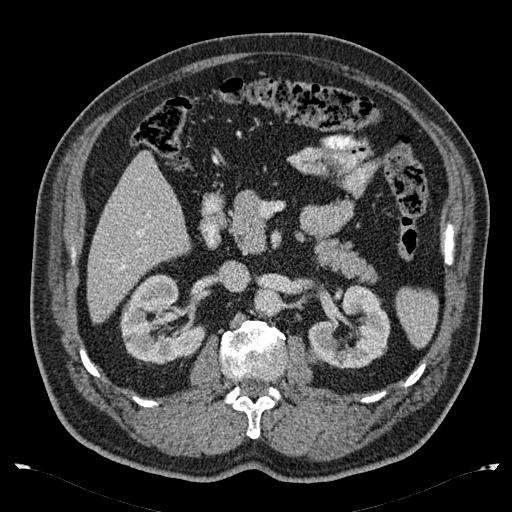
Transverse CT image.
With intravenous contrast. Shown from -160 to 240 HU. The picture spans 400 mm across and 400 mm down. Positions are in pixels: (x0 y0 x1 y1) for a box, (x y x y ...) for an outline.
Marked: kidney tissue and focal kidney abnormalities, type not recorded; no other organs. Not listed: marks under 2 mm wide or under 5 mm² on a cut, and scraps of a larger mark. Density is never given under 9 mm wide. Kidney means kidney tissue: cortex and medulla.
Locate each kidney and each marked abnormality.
Right kidney tissue: outline (155 275 163 275 173 280 178 286 179 297 177 302 169 308 157 311 153 310 146 313 145 318 152 324 150 333 151 336 156 340 161 337 178 337 187 328 197 325 204 326 206 332 205 338 202 340 201 346 193 355 181 356 176 358 174 361 167 362 166 364 156 364 155 362 140 360 139 358 131 355 128 352 125 344 129 344 131 342 133 336 131 334 127 337 123 337 122 328 121 331 121 320 123 319 124 312 127 312 129 310 129 301 131 300 133 293 142 283 144 283 147 279), at the level of its middle third. Left kidney tissue: outline (351 287 362 287 369 289 378 297 381 307 388 316 390 333 388 339 388 346 385 346 381 349 381 351 384 353 383 356 376 358 371 364 366 366 345 368 328 364 327 362 322 360 323 357 317 351 310 350 311 344 310 339 308 338 308 333 310 332 312 326 315 324 322 323 323 321 329 321 334 325 335 332 333 335 334 337 338 340 340 349 346 347 352 348 356 346 358 340 361 338 360 328 364 324 364 316 360 312 352 315 348 315 344 312 344 294 346 293 347 289).
- Lesion of the right kidney, anterolateral part, 8 x 5 mm, at (121 301 131 313).
- The right kidney has a lesion of 8 x 7 mm, posterolateral part, at (122 333 134 345).
- Lesion of the left kidney, at (304 349 324 365); only its edge is cut here.
- The left kidney has a lesion of 6 x 5 mm, posterolateral part, at (380 345 389 354).